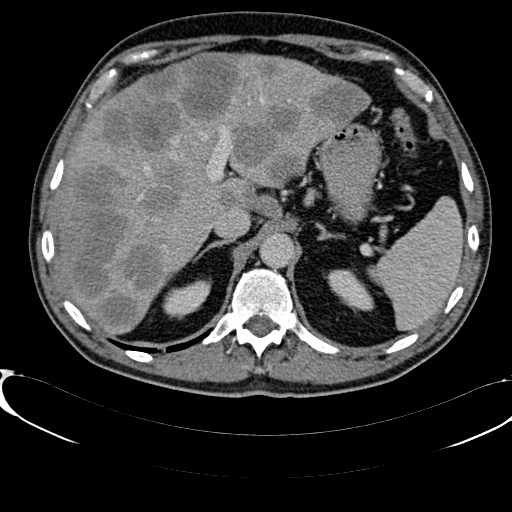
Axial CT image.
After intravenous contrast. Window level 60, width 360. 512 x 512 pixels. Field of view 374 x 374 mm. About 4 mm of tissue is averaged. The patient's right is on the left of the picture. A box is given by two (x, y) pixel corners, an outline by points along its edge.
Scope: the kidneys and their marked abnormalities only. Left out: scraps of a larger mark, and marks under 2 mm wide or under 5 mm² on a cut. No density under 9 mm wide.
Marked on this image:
Right kidney tissue: outline (199, 281) (209, 283) (209, 293) (199, 308) (193, 309) (188, 313) (176, 313) (175, 315) (171, 315) (164, 309) (164, 303) (166, 302) (166, 298) (172, 290) (182, 289) (183, 287) (192, 285) (193, 283); the slice crosses its upper pole. Left kidney tissue: outline (335, 270) (350, 271) (355, 275) (357, 280) (366, 287) (367, 292) (370, 294) (372, 300) (371, 309) (369, 309) (368, 311) (363, 311) (362, 309) (350, 307) (343, 298) (341, 298) (336, 293) (333, 292) (329, 283) (329, 279) (327, 278) (329, 276) (331, 271), at the level of its upper pole.
No focal abnormality is marked in either kidney on this image.